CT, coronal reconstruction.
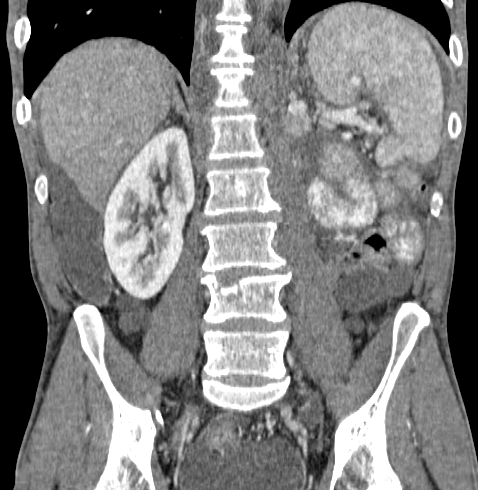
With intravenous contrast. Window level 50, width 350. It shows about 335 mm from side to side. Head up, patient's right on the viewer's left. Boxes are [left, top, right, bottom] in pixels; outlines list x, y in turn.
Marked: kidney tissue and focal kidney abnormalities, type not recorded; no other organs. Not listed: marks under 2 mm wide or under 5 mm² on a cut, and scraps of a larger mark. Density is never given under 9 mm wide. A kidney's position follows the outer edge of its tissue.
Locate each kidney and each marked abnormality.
Right kidney [101, 124, 197, 301]. The left renal fossa holds no kidney.
No focal abnormality is marked in the right kidney on this image.